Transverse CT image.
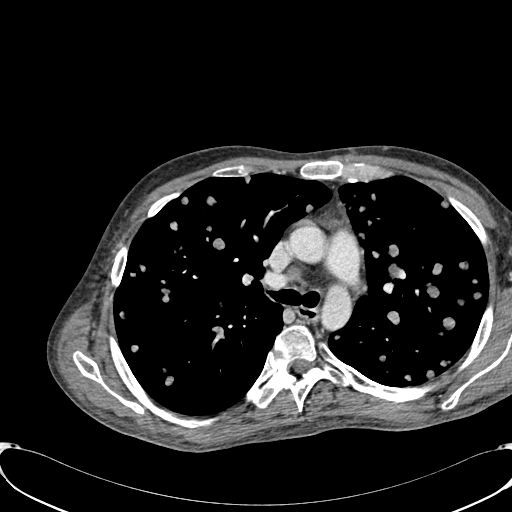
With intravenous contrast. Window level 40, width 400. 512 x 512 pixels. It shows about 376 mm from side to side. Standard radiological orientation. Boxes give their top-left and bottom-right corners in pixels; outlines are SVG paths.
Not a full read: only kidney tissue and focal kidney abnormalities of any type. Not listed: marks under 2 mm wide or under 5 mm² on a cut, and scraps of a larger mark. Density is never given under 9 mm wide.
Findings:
No kidney is on this slice, which lies about 17 cm above the level of the kidneys.